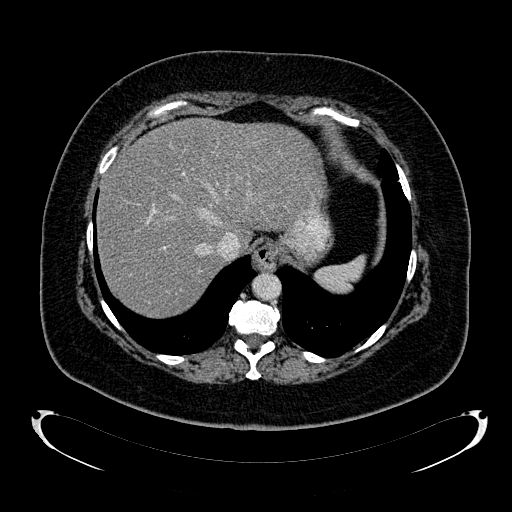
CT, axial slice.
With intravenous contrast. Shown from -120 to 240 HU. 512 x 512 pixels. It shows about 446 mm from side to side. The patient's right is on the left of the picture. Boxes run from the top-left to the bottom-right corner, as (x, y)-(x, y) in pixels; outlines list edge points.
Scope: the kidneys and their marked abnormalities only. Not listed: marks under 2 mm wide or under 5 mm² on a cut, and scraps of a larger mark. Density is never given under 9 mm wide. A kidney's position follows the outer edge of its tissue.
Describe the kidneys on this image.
No kidney is on this slice, which lies roughly 6 cm above the level of the kidneys.